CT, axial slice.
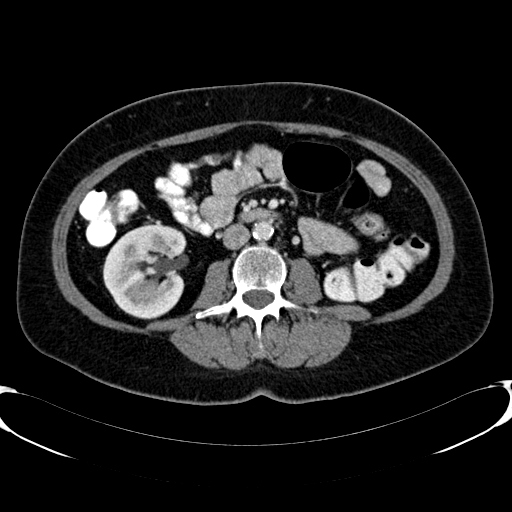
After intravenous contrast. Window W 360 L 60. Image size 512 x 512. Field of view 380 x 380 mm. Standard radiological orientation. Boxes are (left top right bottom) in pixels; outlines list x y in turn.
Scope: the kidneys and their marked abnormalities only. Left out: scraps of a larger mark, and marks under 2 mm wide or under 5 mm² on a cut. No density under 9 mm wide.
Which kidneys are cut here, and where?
Right kidney tissue: outline (146 225 162 225 176 229 180 231 187 240 187 245 183 254 174 257 169 256 168 251 150 251 138 266 138 271 146 280 160 282 172 275 176 275 183 279 184 290 182 297 177 305 164 315 150 319 143 319 133 316 120 309 105 286 103 279 105 259 111 247 123 235 125 235 135 228). The left renal fossa holds no kidney.
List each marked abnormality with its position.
The right kidney shows no marked focal lesion here.